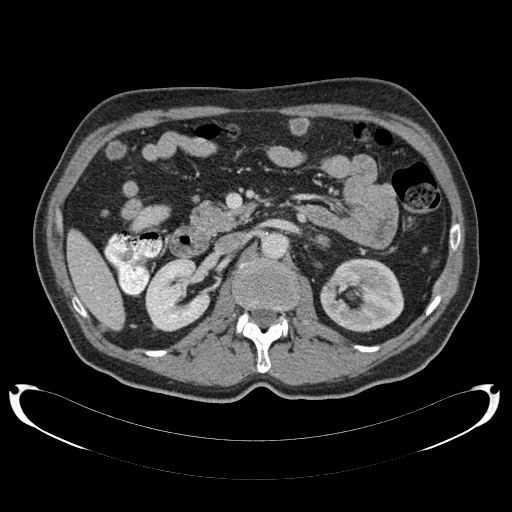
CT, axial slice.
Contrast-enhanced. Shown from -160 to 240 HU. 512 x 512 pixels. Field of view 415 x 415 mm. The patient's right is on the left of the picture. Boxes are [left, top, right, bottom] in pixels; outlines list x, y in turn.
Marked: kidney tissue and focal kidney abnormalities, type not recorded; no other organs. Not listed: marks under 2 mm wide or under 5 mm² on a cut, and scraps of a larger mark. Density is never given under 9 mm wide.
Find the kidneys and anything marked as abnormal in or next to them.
Right kidney tissue: [143, 256, 212, 334], at the level of its interpolar region. The left renal parenchyma is at [319, 257, 405, 334], at the level of its interpolar region.
No focal abnormality is marked in either kidney on this image.